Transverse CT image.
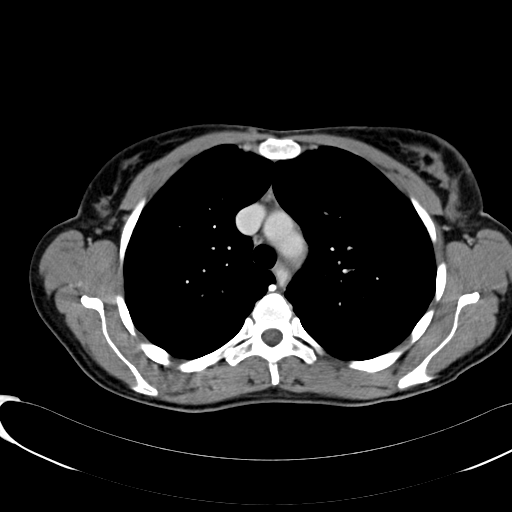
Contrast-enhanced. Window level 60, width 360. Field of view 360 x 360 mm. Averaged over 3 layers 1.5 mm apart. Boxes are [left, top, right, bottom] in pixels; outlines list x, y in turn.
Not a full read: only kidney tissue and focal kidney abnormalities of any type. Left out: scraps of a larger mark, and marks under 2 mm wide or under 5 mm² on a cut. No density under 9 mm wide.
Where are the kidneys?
The slice lies above the level of the kidneys, by roughly 18 cm; no kidney tissue is cut.
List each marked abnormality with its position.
None.